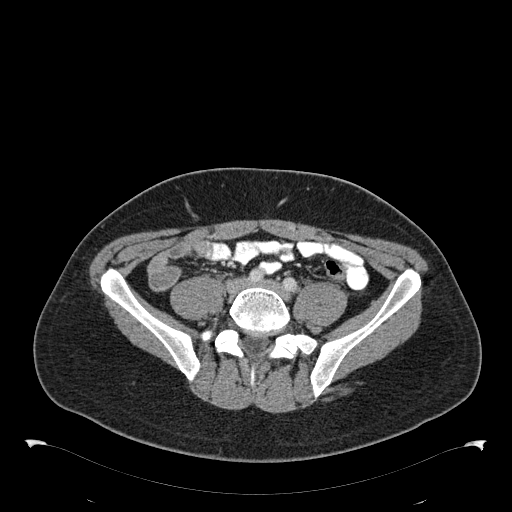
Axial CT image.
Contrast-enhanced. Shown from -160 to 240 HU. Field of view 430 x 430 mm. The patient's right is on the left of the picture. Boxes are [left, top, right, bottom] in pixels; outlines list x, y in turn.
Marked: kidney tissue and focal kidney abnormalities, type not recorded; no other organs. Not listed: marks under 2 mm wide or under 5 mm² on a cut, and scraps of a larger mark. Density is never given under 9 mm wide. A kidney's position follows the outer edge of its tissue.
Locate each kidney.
The slice lies below the level of the kidneys, by roughly 8 cm; no kidney tissue is cut.
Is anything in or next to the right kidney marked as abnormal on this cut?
No.
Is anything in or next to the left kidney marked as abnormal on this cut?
No.